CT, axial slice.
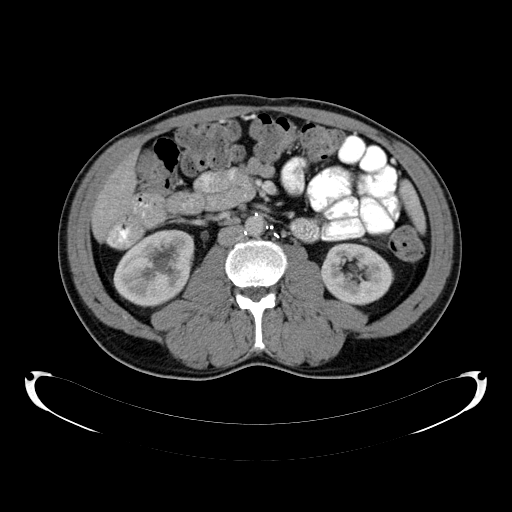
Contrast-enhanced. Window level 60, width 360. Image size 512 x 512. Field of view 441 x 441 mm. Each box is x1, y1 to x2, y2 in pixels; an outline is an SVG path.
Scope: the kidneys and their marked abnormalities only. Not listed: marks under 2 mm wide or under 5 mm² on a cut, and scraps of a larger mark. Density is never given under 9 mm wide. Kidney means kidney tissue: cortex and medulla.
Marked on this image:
Right kidney tissue: outline M166 230L183 231L193 240L194 258L188 270L185 284L182 290L175 297L163 304L157 306H141L135 304L124 297L119 290L116 289V286L114 285V275L121 261L133 246L149 236Z. Left kidney tissue: outline M339 244H358L367 246L372 248L375 252L381 255L388 262L394 279L392 280L391 286L387 293L374 302L367 304H349L339 300L327 289L323 279V264L327 253L333 246Z.
No focal abnormality is marked in the left kidney on this image.